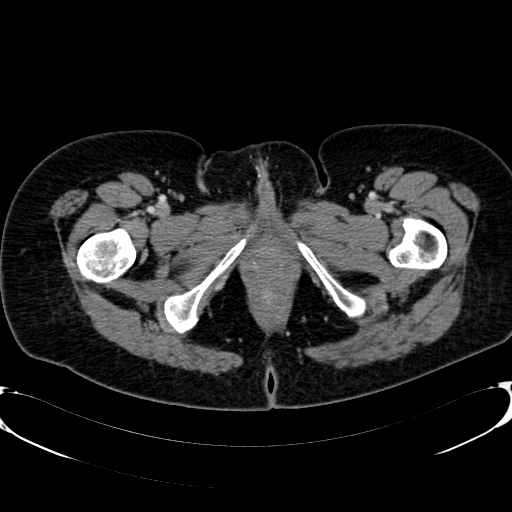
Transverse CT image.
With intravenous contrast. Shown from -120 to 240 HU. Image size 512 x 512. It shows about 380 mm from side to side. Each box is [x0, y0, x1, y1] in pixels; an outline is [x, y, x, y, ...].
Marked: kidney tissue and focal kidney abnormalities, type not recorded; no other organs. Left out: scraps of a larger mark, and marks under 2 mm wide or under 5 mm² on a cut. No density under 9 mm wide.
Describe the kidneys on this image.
This slice is about 20 cm below the level of the kidney and shows no kidney.